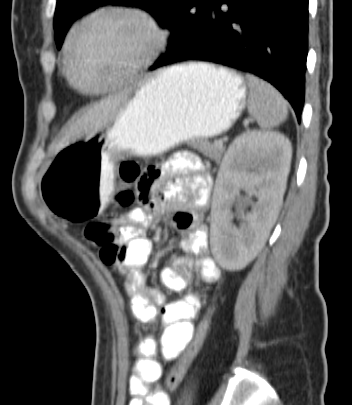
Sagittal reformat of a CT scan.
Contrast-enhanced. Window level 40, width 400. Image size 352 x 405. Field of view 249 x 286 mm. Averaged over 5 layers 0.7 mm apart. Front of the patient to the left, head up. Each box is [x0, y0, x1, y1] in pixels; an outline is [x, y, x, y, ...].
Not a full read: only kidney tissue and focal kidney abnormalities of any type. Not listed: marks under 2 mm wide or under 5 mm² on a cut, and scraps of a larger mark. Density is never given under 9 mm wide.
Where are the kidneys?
Left kidney tissue: [208, 128, 294, 274].
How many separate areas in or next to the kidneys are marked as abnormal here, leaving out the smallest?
None.
No focal abnormality is marked in the left kidney on this image.